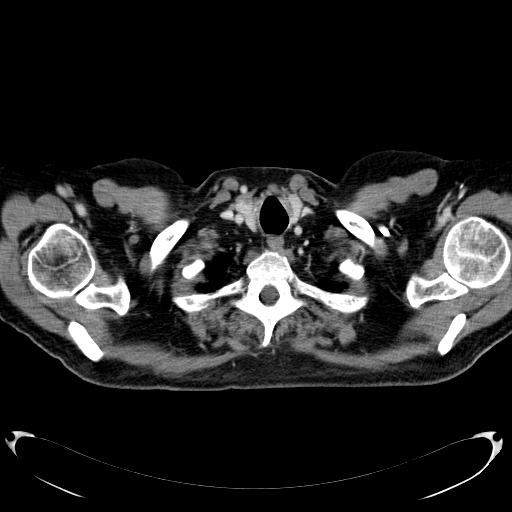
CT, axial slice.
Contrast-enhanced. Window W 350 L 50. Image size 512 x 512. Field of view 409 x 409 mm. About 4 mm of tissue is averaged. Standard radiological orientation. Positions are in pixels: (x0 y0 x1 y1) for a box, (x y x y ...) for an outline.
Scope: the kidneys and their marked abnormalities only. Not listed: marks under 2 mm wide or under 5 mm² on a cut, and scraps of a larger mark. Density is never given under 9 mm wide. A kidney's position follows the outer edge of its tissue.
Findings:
The slice lies above the level of the kidneys, by about 25 cm; no kidney tissue is cut.